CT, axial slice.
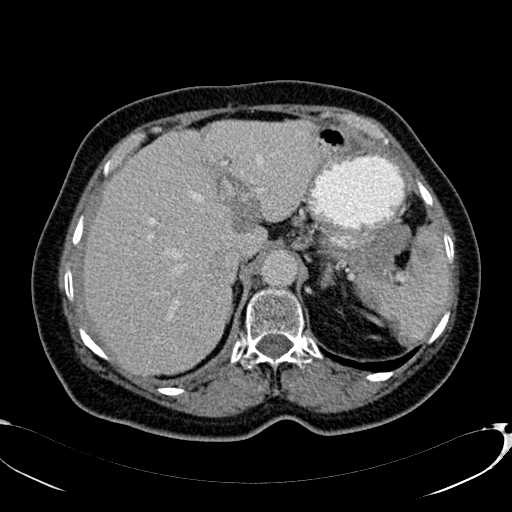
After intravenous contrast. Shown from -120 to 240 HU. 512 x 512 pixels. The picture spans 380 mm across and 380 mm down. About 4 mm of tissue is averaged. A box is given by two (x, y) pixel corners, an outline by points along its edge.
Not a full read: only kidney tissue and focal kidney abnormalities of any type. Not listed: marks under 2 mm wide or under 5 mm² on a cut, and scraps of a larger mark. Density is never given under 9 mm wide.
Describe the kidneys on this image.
The slice lies above the level of the kidneys, by less than 3 cm; no kidney tissue is cut.